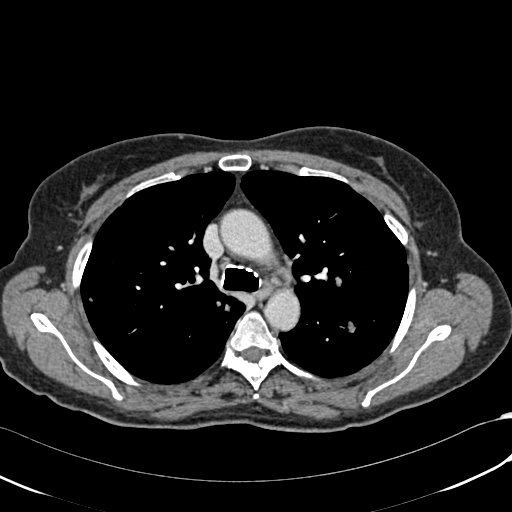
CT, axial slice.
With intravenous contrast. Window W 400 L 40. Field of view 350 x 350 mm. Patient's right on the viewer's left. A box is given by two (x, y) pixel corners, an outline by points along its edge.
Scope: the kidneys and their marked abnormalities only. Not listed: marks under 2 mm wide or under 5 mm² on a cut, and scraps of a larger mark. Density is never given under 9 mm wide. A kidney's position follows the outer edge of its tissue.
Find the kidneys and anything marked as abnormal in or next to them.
The slice lies above the level of the kidneys, by roughly 18 cm; no kidney tissue is cut.